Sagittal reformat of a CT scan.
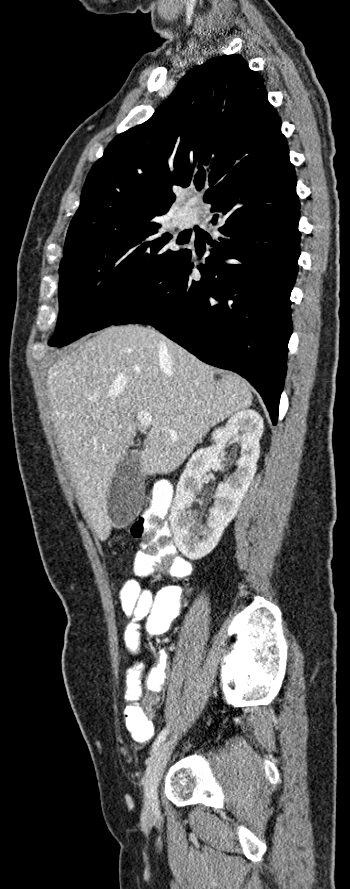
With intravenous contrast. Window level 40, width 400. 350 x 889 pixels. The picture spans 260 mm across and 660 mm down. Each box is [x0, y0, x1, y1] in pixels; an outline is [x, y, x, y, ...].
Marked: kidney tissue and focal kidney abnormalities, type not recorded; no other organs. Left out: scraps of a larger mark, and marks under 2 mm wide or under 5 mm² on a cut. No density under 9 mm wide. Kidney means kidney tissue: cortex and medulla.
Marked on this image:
Right kidney tissue: [168, 408, 265, 560].
The right kidney shows no marked lesion here.